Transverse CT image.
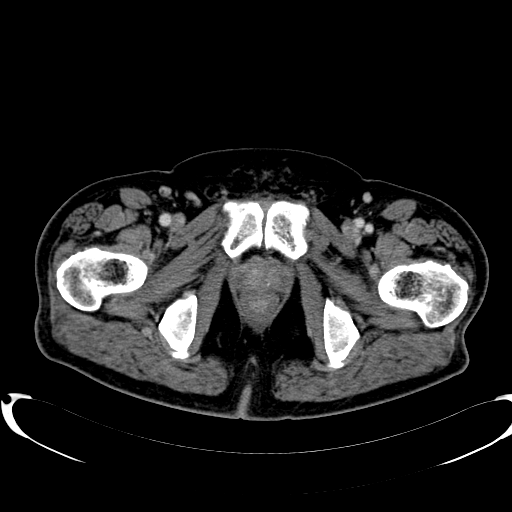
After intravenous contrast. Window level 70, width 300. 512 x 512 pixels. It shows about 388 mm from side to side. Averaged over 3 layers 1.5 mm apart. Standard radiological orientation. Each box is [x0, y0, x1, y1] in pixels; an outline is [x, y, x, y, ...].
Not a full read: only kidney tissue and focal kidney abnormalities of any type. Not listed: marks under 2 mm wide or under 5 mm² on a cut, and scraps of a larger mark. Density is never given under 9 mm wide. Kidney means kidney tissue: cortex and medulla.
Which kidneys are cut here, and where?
The slice lies below the level of the kidneys, by roughly 18 cm; no kidney tissue is cut.
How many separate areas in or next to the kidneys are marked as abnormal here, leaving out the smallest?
None.